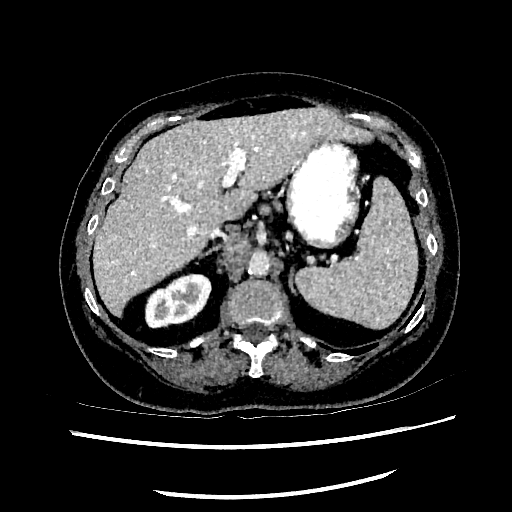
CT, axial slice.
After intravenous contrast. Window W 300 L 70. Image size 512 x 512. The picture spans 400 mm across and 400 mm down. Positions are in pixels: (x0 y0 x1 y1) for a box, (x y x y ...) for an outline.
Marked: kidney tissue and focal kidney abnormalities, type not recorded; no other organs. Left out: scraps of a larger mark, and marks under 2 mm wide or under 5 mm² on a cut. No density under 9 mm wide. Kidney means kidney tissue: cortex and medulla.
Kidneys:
Right kidney (145 274 213 330), at the level of its upper pole. The left kidney is not seen on this cut.
No focal abnormality is marked in the right kidney on this image.